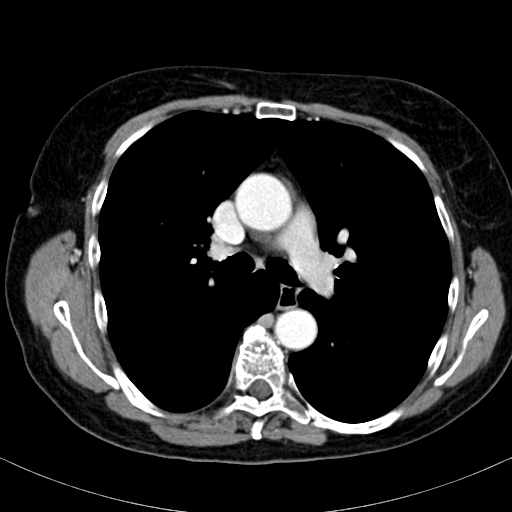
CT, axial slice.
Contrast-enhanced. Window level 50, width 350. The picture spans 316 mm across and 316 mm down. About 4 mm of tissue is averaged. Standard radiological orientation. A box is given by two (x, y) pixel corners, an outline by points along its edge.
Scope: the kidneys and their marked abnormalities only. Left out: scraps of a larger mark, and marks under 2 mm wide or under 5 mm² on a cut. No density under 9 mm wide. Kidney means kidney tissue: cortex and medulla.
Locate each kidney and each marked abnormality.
This slice is about 9 cm above the level of the kidneys and shows no kidney.